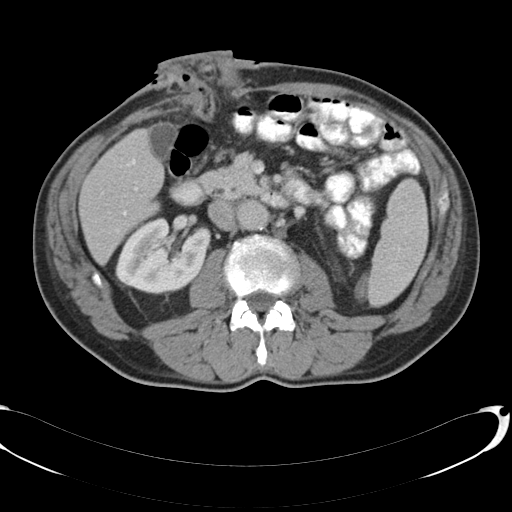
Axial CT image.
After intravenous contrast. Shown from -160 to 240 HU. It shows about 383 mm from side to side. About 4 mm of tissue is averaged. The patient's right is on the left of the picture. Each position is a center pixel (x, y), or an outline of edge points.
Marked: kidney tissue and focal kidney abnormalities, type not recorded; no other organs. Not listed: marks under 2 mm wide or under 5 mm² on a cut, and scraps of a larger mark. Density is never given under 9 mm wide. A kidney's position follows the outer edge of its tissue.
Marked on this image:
Right kidney tissue: outline (156, 219) (164, 219) (168, 225) (167, 241) (170, 243) (170, 246) (165, 245) (164, 246) (167, 250) (167, 258) (169, 262) (170, 262) (182, 250) (183, 245) (188, 237) (192, 235) (195, 231) (199, 229) (207, 229) (210, 231) (209, 249) (206, 252) (205, 261) (203, 262) (199, 273) (187, 285) (181, 287) (180, 289) (159, 294) (148, 293) (147, 291) (138, 290) (135, 287) (126, 285) (125, 283) (120, 281) (118, 275) (116, 274) (120, 254) (122, 253) (123, 247) (128, 239) (140, 227) (146, 225) (147, 223) (155, 221), at the level of its mid portion. The left kidney ends at about this level.
The right kidney shows no marked abnormality here.